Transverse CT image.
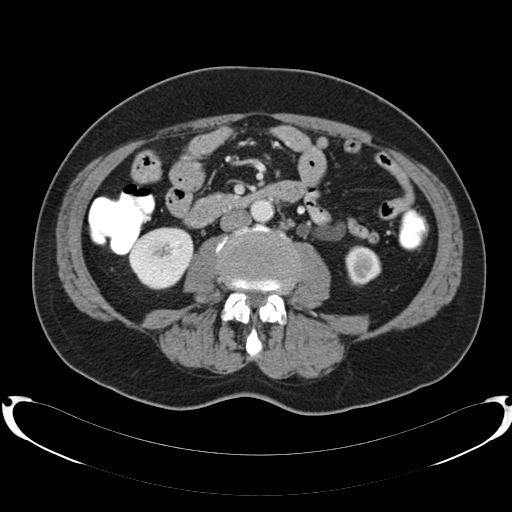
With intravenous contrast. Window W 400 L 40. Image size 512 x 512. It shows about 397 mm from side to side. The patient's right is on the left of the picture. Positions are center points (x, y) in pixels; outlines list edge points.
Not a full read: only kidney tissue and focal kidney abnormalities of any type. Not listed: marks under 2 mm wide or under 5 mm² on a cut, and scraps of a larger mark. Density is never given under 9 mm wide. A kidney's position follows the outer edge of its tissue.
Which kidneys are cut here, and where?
Right kidney tissue: outline (166, 227) (181, 229) (186, 232) (186, 234) (189, 234) (188, 236) (193, 243) (193, 252) (189, 263) (176, 282) (167, 287) (156, 288) (143, 282) (140, 279) (130, 265) (130, 254) (142, 236) (152, 231) (156, 231) (159, 228); the slice crosses its lower third. Left kidney tissue: outline (355, 246) (364, 246) (365, 248) (374, 251) (379, 258) (380, 262) (379, 275) (365, 285) (353, 285) (350, 278) (348, 277) (346, 258) (348, 253), cut through its lower third.
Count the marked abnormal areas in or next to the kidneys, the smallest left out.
None.
No focal lesion is recorded in either kidney on this cut.